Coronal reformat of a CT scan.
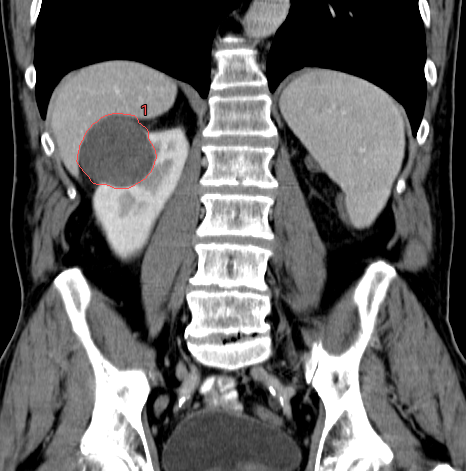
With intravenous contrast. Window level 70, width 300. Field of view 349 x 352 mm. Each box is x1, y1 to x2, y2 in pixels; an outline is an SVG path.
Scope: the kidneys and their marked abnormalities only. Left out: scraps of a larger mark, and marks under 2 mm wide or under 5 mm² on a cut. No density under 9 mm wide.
Right kidney tissue: outline M172 128H181L185 133L188 143V152L181 175L169 200L160 212L151 230L150 236L143 248L131 257H120L111 248L107 240V237L95 214L93 201L95 192L100 183H107L113 186H130L144 178L150 171L155 158L154 151L147 140V133Z. The left kidney is not seen on this cut.
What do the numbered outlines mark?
1. Focal abnormality of the right kidney, lateral upper pole, 58 by 54 mm, attenuation near 35 HU, lower than the kidney tissue beside it (about 135 HU).